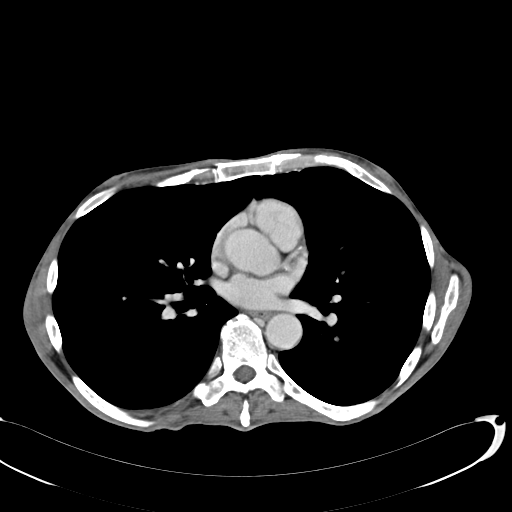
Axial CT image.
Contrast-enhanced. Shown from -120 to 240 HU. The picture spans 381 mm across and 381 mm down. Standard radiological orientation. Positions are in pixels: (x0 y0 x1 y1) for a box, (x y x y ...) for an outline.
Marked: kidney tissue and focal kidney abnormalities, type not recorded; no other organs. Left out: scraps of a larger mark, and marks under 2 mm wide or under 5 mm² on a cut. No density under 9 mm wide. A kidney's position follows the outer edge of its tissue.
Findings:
No kidney is on this slice, which lies roughly 18 cm above the level of the kidney.